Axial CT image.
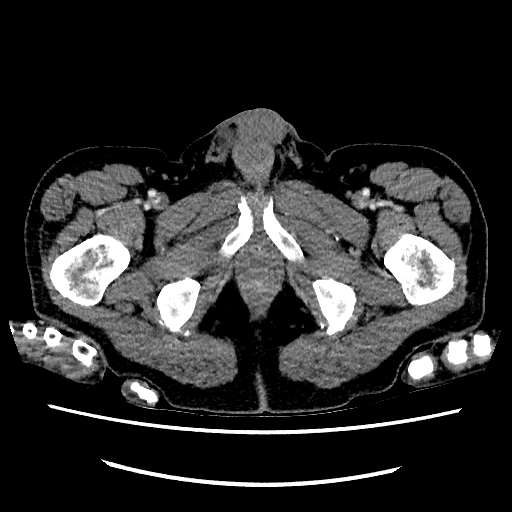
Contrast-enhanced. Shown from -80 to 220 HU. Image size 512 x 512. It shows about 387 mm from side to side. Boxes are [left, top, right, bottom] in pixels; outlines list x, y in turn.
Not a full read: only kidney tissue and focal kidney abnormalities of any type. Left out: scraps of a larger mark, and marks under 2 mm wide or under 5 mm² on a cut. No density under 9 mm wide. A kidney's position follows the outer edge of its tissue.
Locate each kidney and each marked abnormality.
This slice is about 22 cm below the level of the kidney and shows no kidney.